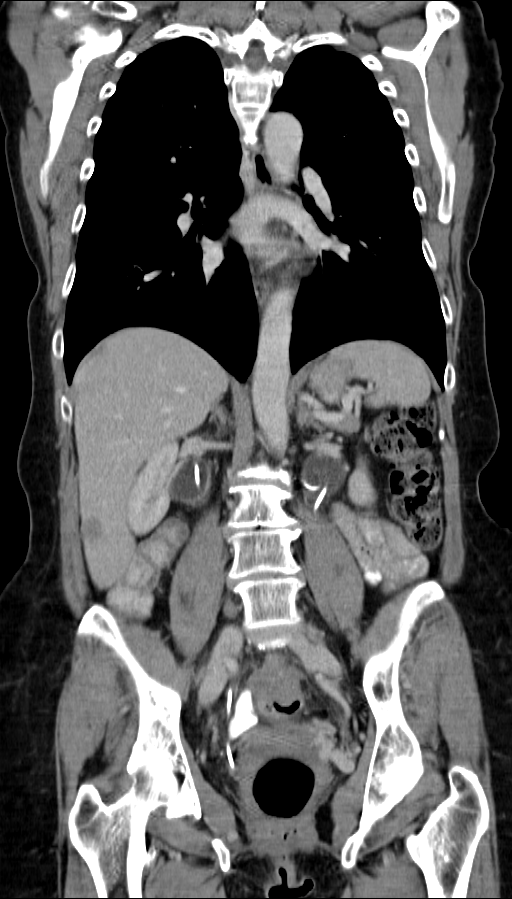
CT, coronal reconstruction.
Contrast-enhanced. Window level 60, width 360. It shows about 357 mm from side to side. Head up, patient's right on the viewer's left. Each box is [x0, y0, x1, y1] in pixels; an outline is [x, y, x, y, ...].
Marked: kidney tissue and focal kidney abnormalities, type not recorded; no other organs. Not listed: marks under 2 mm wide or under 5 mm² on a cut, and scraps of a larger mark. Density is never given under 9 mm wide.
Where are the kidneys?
Right kidney [127, 441, 180, 536]. Left kidney tissue: [347, 462, 377, 508].
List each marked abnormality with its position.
No focal abnormality is recorded in either kidney on this cut.